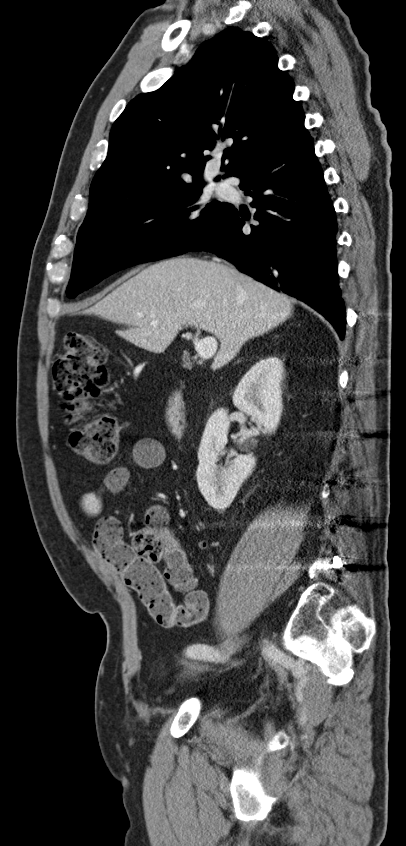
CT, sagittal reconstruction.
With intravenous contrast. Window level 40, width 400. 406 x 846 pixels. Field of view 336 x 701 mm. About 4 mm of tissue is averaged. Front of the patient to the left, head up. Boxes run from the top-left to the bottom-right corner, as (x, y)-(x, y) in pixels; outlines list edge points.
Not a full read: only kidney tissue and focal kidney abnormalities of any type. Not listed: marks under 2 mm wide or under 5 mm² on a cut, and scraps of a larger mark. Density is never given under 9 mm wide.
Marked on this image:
Right kidney tissue: in two parts, outline (223, 408) (227, 413) (230, 425) (227, 433) (225, 450) (220, 457) (220, 459) (224, 461) (227, 457) (233, 458) (236, 454) (250, 455) (253, 460) (253, 465) (250, 470) (250, 474) (240, 486) (231, 504) (226, 510) (217, 511) (207, 502) (199, 488) (197, 482) (197, 468) (199, 465) (198, 455) (207, 425) (212, 415) and outline (270, 357) (274, 357) (281, 363) (284, 372) (282, 377) (282, 404) (279, 422) (276, 429) (272, 433) (267, 434) (261, 429) (260, 425) (254, 418) (252, 418) (241, 411) (239, 408) (237, 408) (233, 401) (233, 397) (237, 385) (248, 371) (258, 362).
The right kidney shows no marked lesion here.